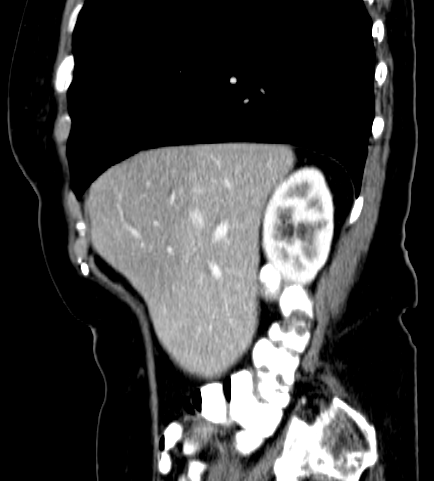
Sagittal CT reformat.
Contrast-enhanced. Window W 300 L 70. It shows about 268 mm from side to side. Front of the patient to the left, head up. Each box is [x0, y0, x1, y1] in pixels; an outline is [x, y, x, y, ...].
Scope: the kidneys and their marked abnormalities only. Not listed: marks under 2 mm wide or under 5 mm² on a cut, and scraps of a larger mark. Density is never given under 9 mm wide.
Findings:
Right kidney tissue: [262, 166, 336, 288].
- The right kidney has a focal abnormality of 7 x 4 mm, posterior middle third, at [314, 219, 326, 229].